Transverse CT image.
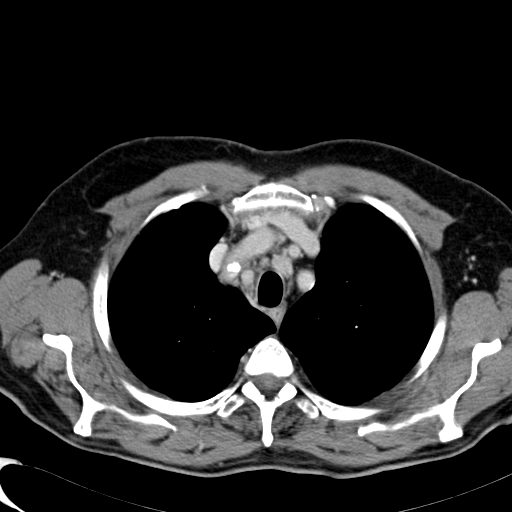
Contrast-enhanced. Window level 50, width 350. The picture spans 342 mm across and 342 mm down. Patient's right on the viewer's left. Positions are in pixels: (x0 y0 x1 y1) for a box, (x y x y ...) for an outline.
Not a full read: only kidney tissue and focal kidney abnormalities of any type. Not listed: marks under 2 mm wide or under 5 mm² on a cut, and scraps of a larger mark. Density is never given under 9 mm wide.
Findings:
The slice lies above the level of the kidneys, by about 23 cm; no kidney tissue is cut.